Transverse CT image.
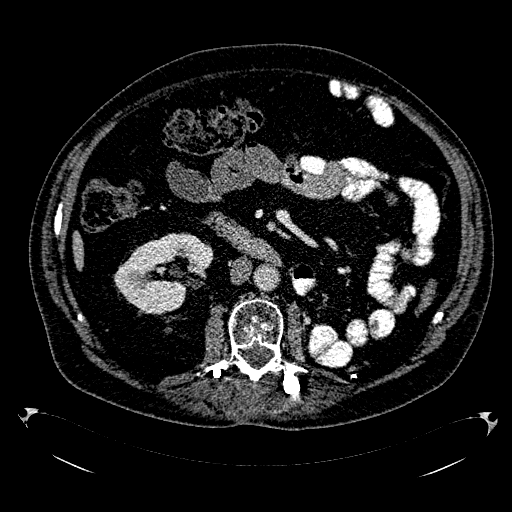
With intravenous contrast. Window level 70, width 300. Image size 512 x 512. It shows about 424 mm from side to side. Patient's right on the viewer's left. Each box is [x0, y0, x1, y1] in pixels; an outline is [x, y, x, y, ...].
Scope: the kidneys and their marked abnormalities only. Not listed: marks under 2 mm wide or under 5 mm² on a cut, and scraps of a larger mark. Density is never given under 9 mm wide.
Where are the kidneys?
Right kidney tissue: [113, 232, 213, 315]. There is no left kidney.
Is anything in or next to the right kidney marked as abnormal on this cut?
None to list on this cut.
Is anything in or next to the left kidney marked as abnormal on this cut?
No.